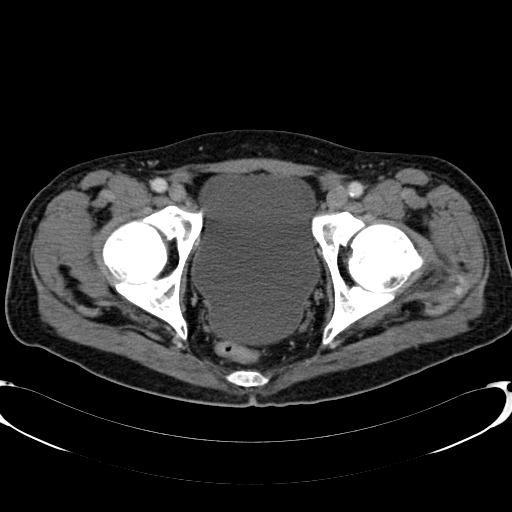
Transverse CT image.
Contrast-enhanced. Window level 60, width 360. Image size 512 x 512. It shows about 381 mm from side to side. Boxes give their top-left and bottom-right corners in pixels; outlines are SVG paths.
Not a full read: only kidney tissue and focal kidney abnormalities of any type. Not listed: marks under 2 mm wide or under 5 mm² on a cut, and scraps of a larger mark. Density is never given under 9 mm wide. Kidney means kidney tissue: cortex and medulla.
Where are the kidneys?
No kidney is on this slice, which lies about 18 cm below the level of the kidneys.
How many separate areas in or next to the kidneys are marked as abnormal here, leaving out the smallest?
None.